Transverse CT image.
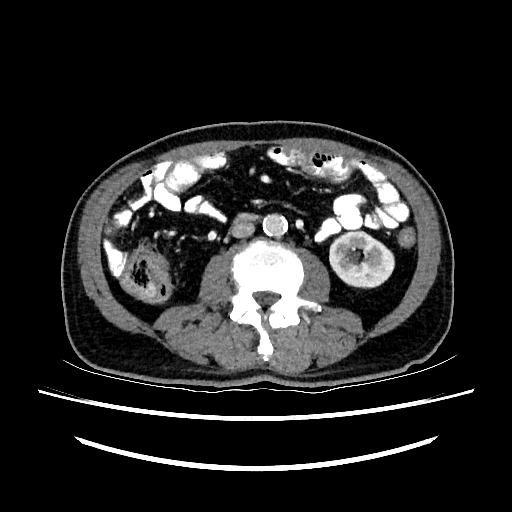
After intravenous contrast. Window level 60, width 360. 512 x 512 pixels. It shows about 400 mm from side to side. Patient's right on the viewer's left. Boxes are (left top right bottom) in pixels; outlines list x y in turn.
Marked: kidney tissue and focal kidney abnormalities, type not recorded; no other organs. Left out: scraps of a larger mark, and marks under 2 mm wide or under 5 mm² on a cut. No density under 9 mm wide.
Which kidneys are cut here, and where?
The right kidney is not seen on this cut. The left renal parenchyma is at (327 229 397 291).
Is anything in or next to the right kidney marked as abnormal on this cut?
No.
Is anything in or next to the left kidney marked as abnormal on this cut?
No. The left kidney shows no marked lesion here.